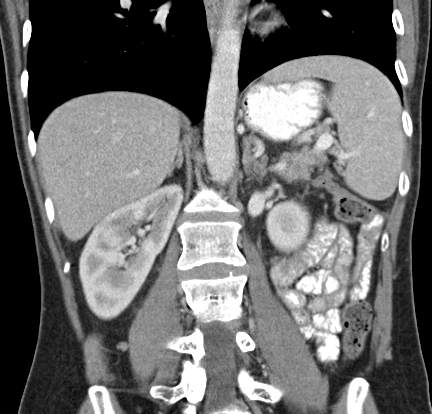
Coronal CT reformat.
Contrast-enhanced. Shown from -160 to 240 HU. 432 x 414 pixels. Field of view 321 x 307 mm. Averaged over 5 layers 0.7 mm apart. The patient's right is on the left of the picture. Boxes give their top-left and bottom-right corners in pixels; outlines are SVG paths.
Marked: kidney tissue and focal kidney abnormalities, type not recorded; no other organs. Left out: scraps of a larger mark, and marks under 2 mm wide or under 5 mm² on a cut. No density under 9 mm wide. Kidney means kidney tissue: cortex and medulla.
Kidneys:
Right kidney tissue: x1=77 y1=183 x2=185 y2=320. Left kidney tissue: x1=265 y1=199 x2=312 y2=254.
The left kidney shows no marked abnormality here.